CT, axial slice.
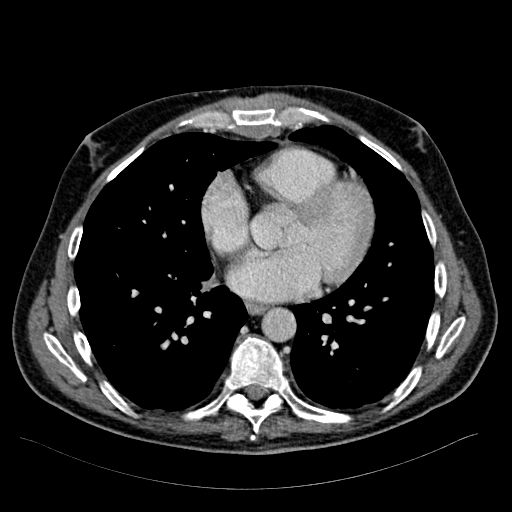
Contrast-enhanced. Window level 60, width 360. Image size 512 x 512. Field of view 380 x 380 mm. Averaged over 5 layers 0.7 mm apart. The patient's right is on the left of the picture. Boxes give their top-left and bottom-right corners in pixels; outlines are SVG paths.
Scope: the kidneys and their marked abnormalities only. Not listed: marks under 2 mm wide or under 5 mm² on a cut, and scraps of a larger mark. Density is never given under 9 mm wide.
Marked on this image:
The slice lies above the level of the kidneys, by roughly 11 cm; no kidney tissue is cut.